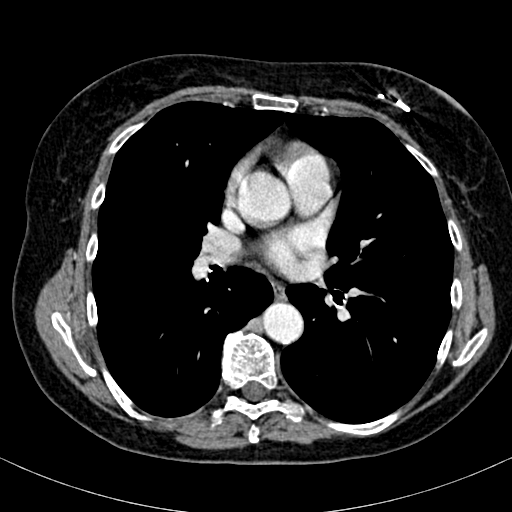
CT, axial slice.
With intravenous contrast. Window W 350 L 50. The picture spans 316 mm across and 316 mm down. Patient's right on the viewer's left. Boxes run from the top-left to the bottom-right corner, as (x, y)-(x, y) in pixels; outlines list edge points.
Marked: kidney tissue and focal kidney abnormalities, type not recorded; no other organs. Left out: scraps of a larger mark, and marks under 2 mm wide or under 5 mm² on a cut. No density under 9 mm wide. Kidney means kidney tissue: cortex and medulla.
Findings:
The slice lies above the level of the kidneys, by roughly 7 cm; no kidney tissue is cut.